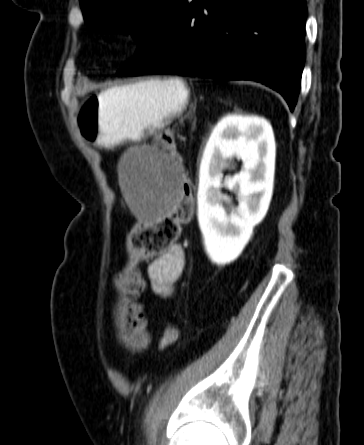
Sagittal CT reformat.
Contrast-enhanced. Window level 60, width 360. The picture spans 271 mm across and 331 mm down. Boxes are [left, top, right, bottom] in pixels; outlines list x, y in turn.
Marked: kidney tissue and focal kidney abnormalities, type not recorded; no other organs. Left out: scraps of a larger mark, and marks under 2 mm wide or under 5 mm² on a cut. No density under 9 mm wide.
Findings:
The left renal parenchyma is at [196, 112, 278, 267].
No lesion is recorded in the left kidney on this cut.